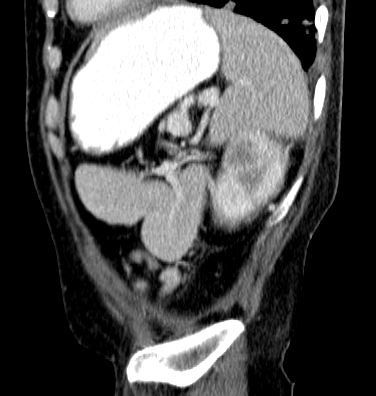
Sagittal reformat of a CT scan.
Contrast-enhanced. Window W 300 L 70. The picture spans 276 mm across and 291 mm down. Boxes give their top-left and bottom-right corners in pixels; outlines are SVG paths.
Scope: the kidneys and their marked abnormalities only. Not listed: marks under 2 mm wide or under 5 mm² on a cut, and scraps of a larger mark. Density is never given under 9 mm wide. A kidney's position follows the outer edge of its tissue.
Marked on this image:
Left kidney x1=212 y1=133 x2=286 y2=223.
The left kidney shows no marked lesion here.